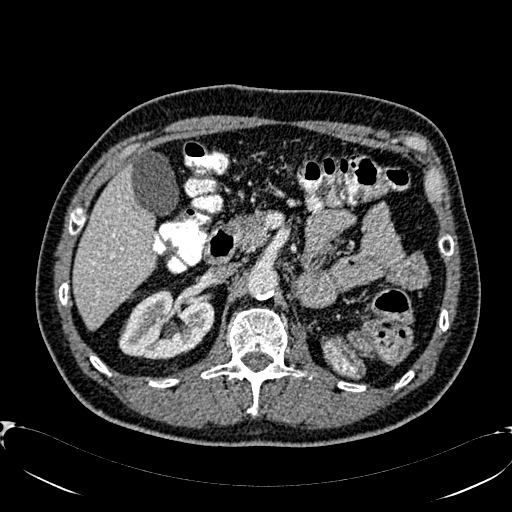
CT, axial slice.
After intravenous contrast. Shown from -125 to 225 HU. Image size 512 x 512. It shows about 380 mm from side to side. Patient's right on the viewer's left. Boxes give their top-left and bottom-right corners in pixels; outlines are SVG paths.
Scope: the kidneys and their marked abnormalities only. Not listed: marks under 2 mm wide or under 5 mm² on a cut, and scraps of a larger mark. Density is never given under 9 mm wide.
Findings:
Right kidney tissue: outline M158 293H169L171 295L172 301L167 321L160 329L159 336L162 339L169 338L176 332L181 333L186 327V325L181 317V313L189 306L198 303H208L212 307L213 320L210 329L197 345L187 351L171 357L147 358L145 356L125 354L127 352L125 351L123 353V349L121 348V339L123 338L133 312L140 304L149 297Z. The left renal fossa holds no kidney.
The right kidney shows no marked focal lesion here.